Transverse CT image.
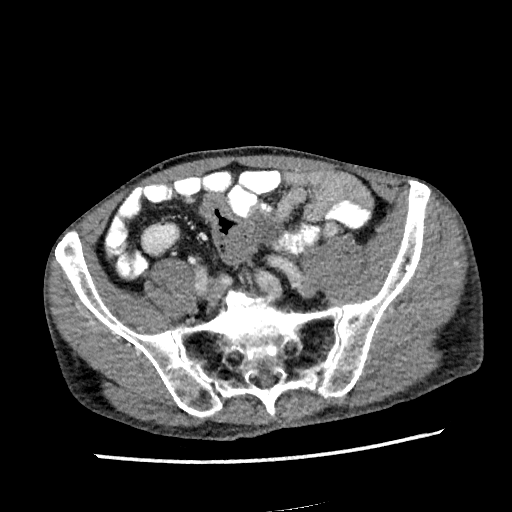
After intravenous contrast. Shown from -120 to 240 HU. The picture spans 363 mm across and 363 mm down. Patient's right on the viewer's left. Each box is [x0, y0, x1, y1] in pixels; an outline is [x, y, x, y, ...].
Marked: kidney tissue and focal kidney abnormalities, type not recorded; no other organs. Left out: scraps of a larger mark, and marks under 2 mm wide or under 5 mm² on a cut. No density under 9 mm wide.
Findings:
This slice is roughly 6 cm below the level of the kidneys and shows no kidney.